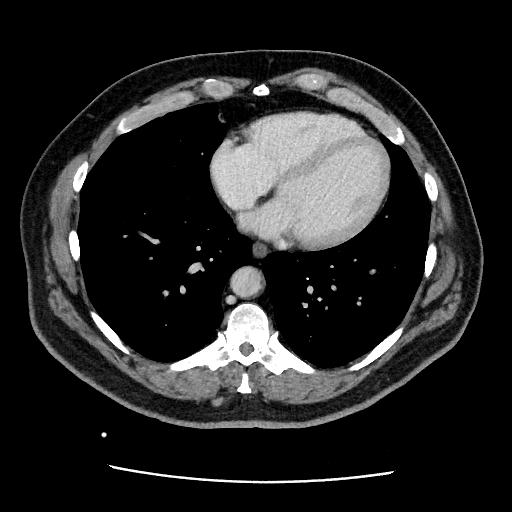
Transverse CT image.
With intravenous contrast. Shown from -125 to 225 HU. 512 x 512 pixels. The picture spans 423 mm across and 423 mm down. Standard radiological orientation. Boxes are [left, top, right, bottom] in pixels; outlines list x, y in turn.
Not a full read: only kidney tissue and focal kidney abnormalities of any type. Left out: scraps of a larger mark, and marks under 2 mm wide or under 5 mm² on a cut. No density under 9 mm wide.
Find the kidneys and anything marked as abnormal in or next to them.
This slice is about 9 cm above the level of the kidneys and shows no kidney.